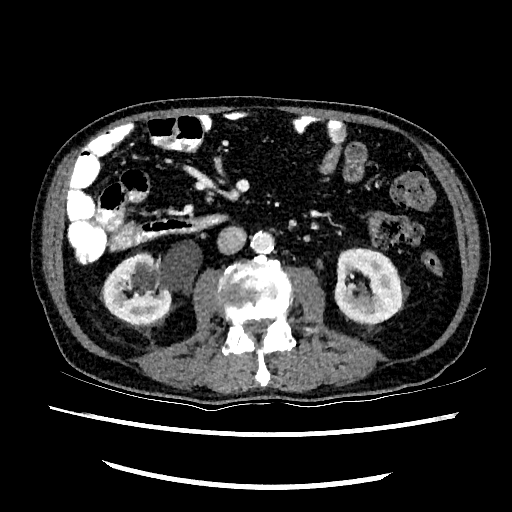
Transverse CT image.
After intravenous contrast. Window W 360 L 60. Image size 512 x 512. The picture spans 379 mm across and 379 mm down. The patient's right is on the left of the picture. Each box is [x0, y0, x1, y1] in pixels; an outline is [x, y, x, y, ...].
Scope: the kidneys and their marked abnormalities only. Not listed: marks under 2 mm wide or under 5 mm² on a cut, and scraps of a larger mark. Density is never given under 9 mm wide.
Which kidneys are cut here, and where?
Right kidney tissue: [101, 251, 172, 328]. Left kidney [333, 245, 406, 326].
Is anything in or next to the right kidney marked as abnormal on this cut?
No. No abnormality is recorded in the right kidney on this cut.
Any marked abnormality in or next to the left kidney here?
No. No focal abnormality is marked in the left kidney on this image.